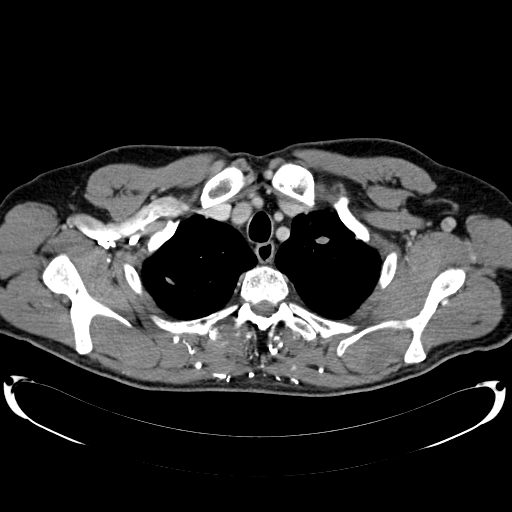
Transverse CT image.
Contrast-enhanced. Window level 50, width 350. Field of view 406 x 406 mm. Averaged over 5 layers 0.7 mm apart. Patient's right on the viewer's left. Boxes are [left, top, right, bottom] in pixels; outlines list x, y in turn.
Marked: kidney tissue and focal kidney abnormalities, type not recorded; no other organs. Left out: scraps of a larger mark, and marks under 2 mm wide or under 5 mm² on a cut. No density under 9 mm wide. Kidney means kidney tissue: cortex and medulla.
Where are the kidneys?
The slice lies above the level of the kidneys, by about 27 cm; no kidney tissue is cut.
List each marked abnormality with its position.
None.